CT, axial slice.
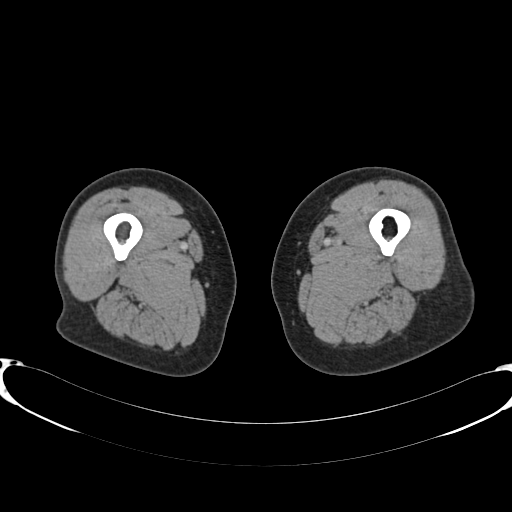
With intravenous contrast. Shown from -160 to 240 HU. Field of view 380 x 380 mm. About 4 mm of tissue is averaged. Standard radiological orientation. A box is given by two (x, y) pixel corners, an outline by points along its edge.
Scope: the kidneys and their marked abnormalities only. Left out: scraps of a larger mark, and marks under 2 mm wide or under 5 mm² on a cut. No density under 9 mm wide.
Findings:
No kidney is on this slice, which lies roughly 34 cm below the level of the kidneys.